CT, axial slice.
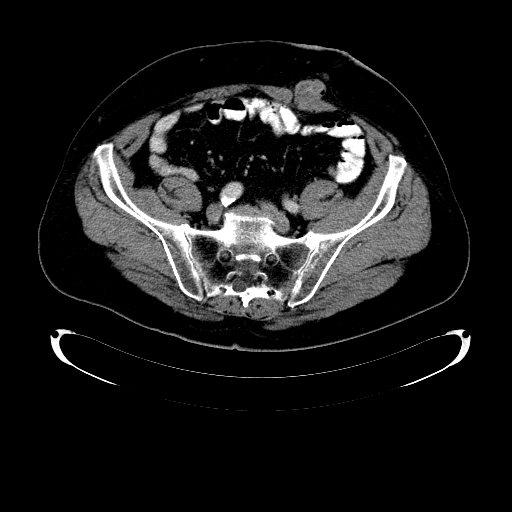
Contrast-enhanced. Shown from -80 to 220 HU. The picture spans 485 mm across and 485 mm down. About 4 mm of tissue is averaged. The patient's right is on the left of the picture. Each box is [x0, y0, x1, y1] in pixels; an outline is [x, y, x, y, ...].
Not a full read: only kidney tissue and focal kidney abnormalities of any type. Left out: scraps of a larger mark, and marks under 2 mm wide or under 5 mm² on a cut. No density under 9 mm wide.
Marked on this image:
The slice lies below the level of the kidneys, by about 7 cm; no kidney tissue is cut.